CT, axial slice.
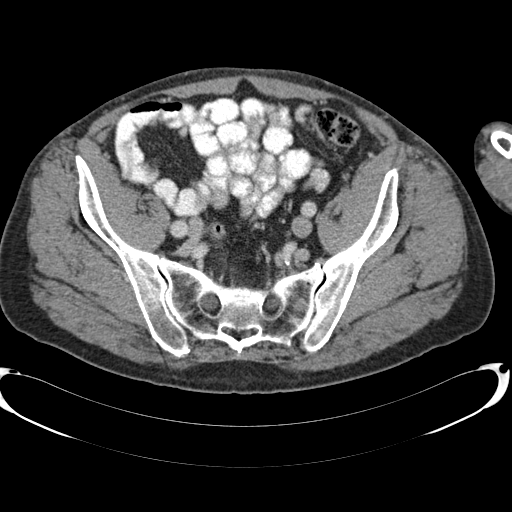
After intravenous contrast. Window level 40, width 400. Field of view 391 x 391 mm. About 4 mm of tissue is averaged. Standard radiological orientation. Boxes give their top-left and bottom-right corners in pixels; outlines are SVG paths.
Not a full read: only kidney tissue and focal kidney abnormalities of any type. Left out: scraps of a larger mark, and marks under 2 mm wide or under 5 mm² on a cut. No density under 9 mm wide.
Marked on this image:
This slice is roughly 9 cm below the level of the kidneys and shows no kidney.